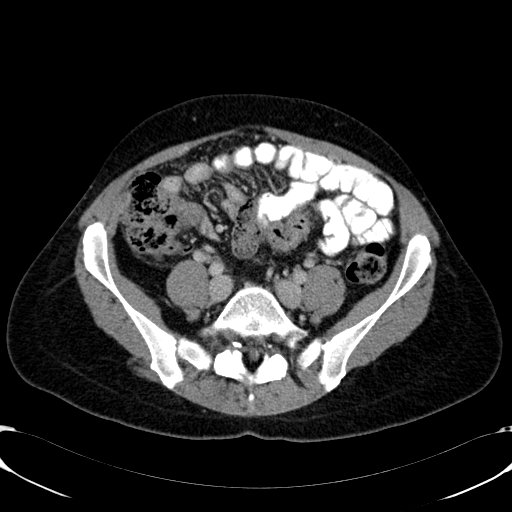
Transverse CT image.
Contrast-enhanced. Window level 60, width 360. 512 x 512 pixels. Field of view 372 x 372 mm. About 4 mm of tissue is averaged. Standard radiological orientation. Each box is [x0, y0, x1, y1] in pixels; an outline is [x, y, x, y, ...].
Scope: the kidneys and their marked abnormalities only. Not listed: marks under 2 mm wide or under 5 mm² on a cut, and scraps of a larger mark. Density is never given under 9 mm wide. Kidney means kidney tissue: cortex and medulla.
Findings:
The slice lies below the level of the kidneys, by about 4 cm; no kidney tissue is cut.